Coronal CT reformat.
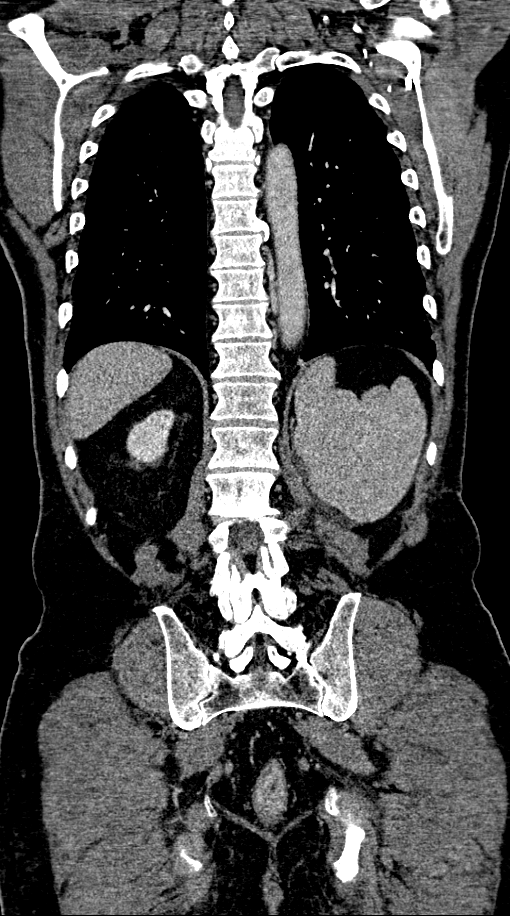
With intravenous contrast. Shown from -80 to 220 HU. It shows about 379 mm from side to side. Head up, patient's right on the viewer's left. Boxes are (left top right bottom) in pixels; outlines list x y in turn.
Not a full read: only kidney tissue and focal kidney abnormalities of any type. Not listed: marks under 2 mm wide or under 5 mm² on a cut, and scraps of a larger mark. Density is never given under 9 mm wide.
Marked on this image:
Right kidney tissue: (127 409 175 465). The left kidney is not seen on this cut.
No focal lesion is recorded in the right kidney on this cut.